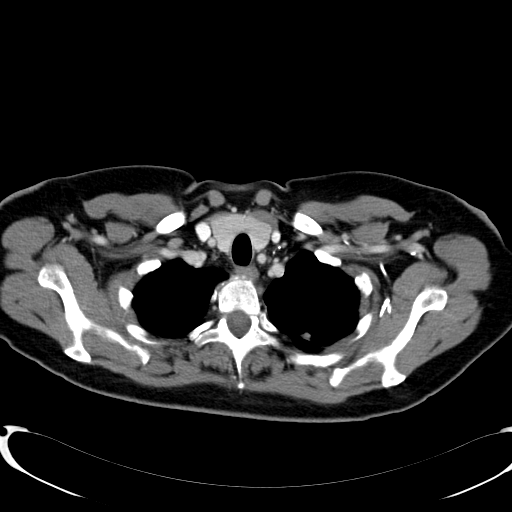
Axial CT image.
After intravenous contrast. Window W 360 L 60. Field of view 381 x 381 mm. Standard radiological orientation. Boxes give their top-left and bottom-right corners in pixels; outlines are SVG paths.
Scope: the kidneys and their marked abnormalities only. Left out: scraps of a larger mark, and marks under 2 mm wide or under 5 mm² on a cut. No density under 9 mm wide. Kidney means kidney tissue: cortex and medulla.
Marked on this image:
No kidney is on this slice, which lies about 24 cm above the level of the kidneys.